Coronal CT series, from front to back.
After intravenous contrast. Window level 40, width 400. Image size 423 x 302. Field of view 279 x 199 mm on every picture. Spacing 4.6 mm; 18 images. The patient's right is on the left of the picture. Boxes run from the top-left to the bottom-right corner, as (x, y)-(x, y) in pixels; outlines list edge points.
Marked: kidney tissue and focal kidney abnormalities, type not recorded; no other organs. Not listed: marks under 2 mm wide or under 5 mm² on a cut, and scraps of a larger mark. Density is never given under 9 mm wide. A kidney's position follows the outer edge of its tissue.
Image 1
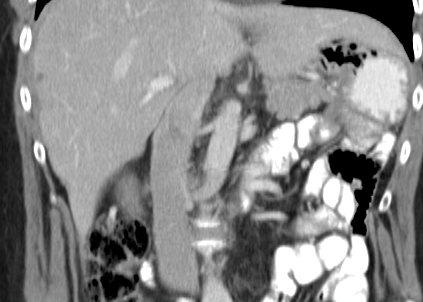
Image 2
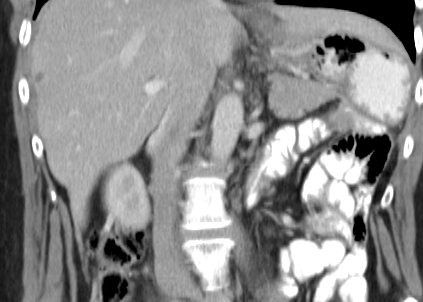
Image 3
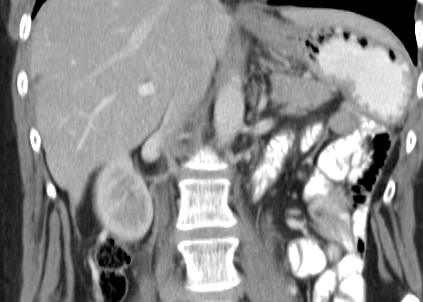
The right kidney comes into view on image 1. Image 2: right kidney (103, 161)-(153, 235). No focal lesion is marked on images 1 to 3.
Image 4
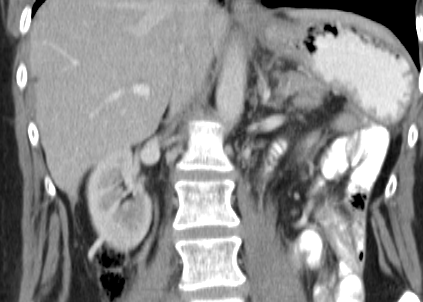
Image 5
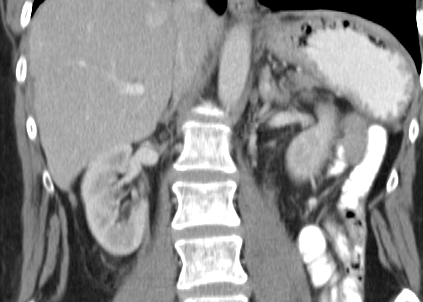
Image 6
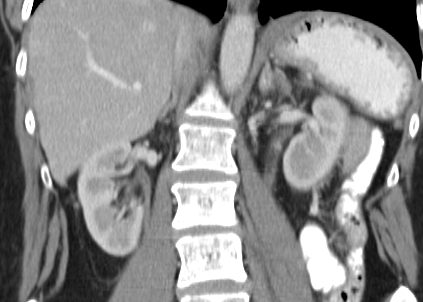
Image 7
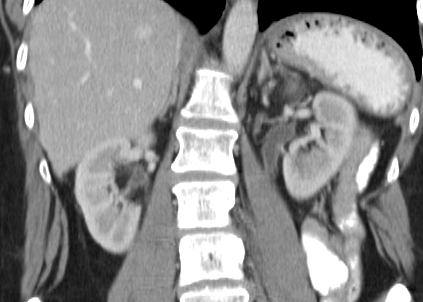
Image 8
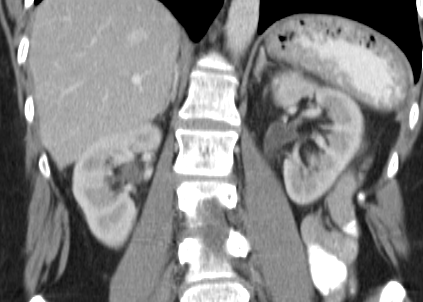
Left kidney: first seen on image 5. Image 4: right kidney (85, 148)-(154, 254). Images 4 to 8: no focal lesion recorded.
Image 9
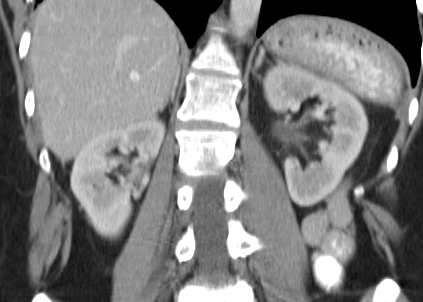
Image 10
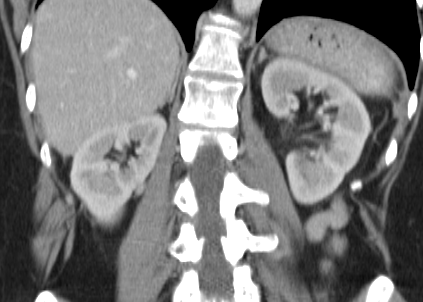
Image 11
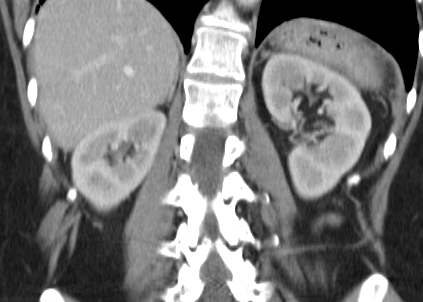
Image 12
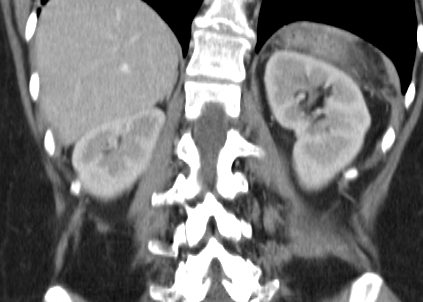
On image 9, right kidney (69, 118)-(167, 240) and left kidney (262, 63)-(369, 209). No focal lesion is marked on images 9 to 12.
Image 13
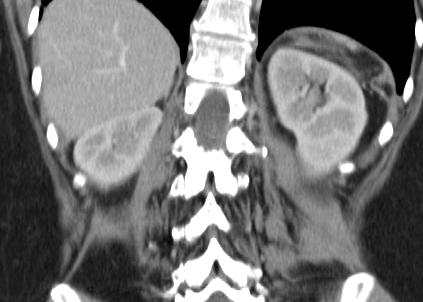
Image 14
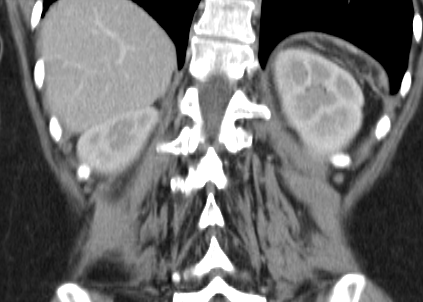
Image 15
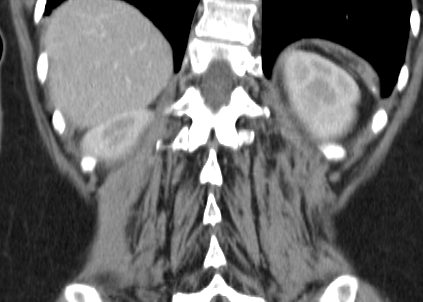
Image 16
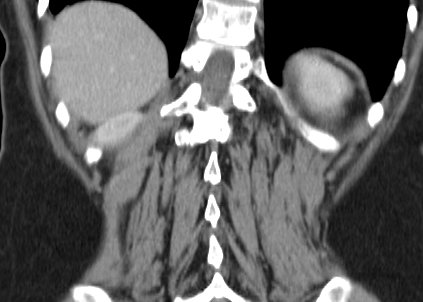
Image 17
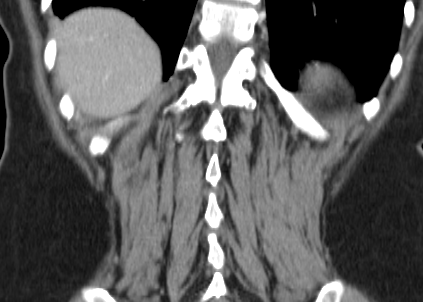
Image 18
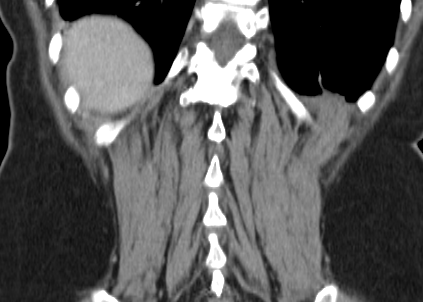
On image 15, right kidney (80, 105)-(155, 164) and left kidney (280, 48)-(361, 143). Images 13 to 18: no focal lesion recorded. The left kidney ends on image 16. The right kidney ends on image 17.
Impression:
Right kidney: about 11 cm long, about 130 mL of kidney tissue, no marked focal lesions.
Left kidney: about 11 cm long, about 140 mL of kidney tissue, no marked focal lesions.